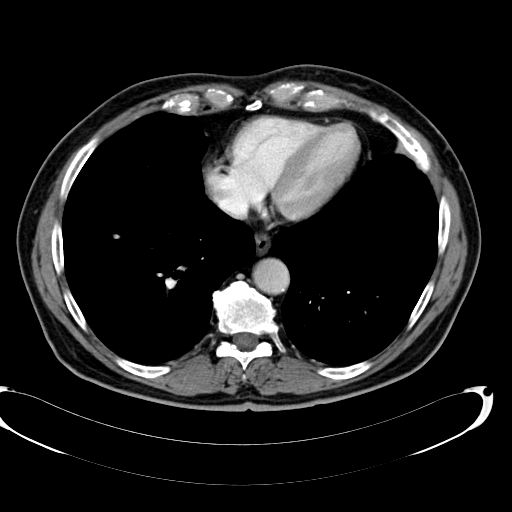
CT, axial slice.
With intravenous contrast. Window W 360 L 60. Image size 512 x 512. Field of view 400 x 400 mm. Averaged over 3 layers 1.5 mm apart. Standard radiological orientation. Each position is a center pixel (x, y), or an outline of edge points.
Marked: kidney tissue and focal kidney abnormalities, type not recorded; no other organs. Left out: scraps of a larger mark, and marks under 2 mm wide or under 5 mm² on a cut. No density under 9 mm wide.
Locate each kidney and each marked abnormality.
This slice is roughly 9 cm above the level of the kidney and shows no kidney.